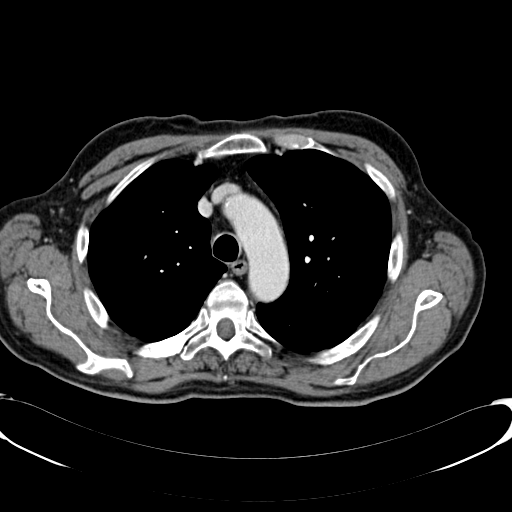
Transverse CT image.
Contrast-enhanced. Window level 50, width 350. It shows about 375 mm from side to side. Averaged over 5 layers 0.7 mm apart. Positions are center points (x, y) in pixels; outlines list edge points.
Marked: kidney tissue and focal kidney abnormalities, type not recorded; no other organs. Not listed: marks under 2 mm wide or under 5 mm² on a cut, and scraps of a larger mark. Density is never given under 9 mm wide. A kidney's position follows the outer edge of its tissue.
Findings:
This slice is about 21 cm above the level of the kidneys and shows no kidney.